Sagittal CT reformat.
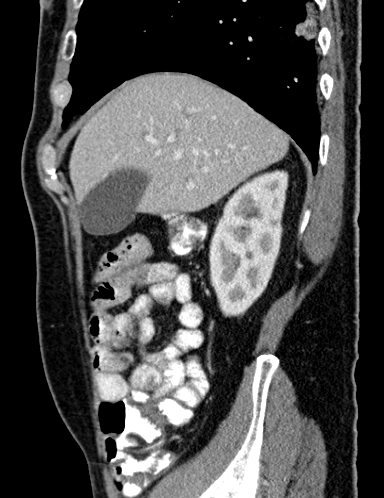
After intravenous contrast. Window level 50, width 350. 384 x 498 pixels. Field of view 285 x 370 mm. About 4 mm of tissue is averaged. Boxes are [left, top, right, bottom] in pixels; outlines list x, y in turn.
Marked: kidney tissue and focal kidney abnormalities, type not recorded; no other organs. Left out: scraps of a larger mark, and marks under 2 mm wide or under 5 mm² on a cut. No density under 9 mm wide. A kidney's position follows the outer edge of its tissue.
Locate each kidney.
Right kidney [209, 170, 289, 316].
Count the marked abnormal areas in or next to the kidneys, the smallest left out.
None.
No focal abnormality is marked in the right kidney on this image.